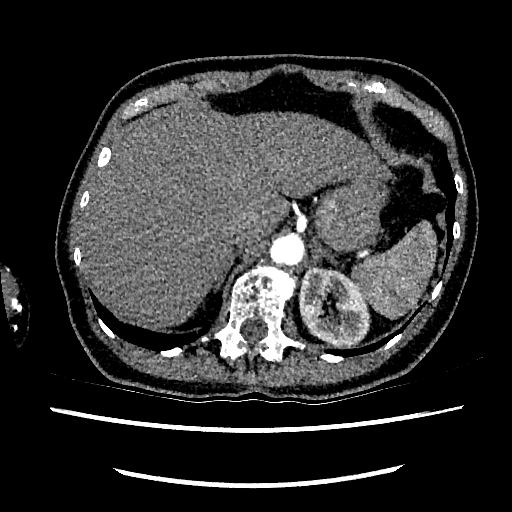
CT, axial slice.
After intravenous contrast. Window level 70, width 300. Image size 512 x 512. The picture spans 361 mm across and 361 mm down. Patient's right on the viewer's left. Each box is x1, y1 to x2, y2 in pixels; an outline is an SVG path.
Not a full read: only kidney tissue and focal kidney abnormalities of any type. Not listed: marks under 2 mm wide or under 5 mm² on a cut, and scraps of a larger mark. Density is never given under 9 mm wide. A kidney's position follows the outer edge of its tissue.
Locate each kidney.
The right kidney is not seen on this cut. The left renal parenchyma is at x1=298 y1=267 x2=371 y2=346.
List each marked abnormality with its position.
No focal abnormality is marked in the left kidney on this image.